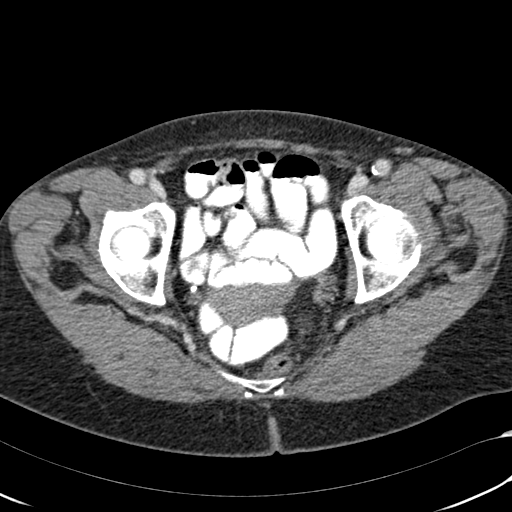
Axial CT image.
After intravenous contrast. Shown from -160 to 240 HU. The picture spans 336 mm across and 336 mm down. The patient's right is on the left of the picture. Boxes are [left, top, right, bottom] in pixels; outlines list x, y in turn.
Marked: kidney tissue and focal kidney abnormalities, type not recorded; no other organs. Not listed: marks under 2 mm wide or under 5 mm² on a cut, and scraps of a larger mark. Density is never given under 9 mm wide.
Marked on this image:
No kidney is on this slice, which lies roughly 14 cm below the level of the kidneys.